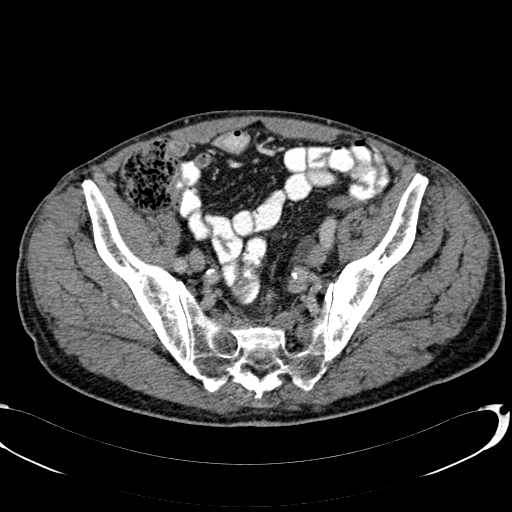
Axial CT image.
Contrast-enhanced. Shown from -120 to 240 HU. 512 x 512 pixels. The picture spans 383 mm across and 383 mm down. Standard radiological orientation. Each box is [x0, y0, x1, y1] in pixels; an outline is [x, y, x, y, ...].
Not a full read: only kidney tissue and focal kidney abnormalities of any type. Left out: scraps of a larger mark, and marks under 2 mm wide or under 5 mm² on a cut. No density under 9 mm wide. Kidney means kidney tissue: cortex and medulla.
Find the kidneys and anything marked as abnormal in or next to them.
No kidney is on this slice, which lies about 4 cm below the level of the kidneys.